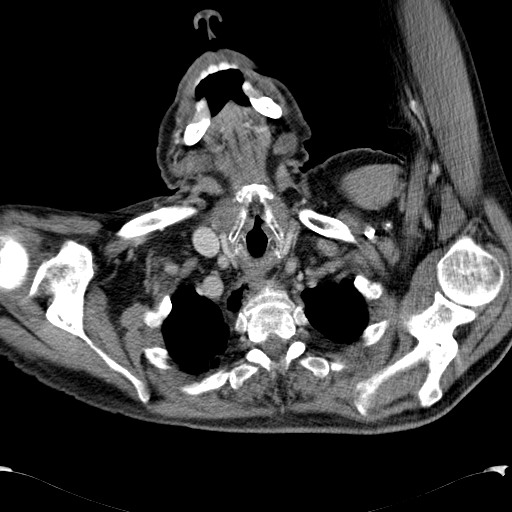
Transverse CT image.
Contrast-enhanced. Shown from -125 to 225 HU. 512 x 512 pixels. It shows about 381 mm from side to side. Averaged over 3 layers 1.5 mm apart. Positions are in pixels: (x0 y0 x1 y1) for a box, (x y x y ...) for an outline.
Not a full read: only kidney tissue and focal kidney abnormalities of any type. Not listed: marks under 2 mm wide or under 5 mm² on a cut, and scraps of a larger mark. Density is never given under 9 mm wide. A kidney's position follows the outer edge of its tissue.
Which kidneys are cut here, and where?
The slice lies above the level of the kidneys, by roughly 25 cm; no kidney tissue is cut.
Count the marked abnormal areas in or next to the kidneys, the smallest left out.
None.